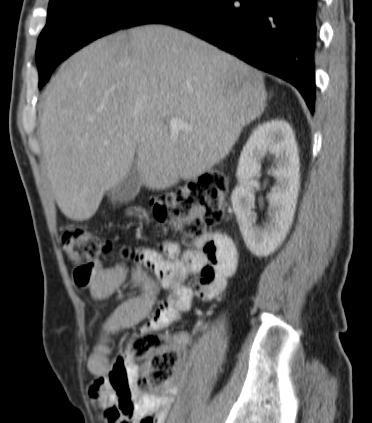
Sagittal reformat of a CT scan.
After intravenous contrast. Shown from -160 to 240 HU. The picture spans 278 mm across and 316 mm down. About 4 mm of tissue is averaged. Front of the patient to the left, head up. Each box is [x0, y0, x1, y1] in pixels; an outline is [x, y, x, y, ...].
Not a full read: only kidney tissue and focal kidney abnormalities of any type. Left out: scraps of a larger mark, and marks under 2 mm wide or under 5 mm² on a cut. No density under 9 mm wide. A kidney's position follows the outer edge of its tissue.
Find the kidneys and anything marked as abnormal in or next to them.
Right kidney tissue: [229, 117, 302, 260].
The right kidney shows no marked focal abnormality here.